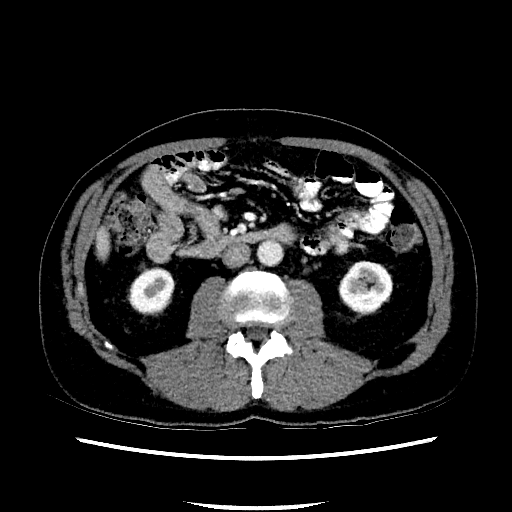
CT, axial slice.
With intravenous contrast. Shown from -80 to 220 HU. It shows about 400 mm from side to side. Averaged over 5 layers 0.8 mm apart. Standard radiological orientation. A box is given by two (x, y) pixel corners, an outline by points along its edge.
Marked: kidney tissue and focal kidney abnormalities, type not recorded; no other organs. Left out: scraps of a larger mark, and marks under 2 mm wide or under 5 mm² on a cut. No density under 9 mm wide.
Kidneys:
Right kidney (129, 267)-(176, 316), cut through its lower pole. Left kidney (337, 259)-(394, 316); the slice crosses its lower pole.
No focal lesion is recorded in either kidney on this cut.